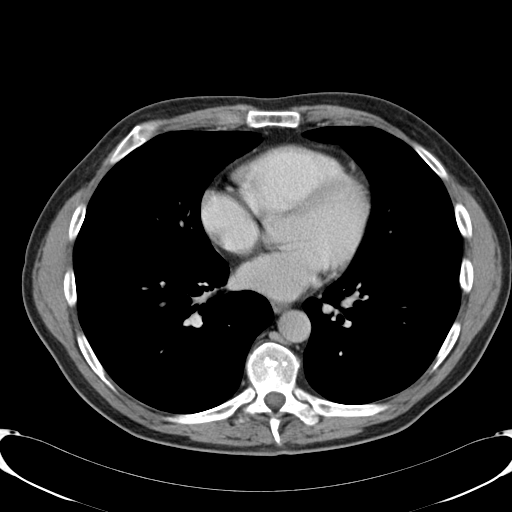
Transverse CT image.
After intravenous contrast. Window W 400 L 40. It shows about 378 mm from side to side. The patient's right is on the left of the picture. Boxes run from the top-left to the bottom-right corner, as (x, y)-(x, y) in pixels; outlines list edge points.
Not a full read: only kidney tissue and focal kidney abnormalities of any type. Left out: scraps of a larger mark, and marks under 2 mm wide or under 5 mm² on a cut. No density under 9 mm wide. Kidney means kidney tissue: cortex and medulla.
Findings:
The slice lies above the level of the kidney, by roughly 12 cm; no kidney tissue is cut.